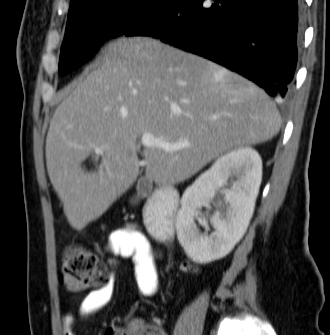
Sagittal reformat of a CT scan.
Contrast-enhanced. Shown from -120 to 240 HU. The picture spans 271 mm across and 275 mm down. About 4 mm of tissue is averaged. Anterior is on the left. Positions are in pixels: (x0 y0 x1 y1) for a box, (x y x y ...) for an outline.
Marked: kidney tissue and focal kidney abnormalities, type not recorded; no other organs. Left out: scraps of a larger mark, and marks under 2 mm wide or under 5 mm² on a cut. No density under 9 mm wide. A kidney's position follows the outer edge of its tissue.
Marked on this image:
Right kidney tissue: outline (241 148 248 148 256 151 262 160 262 178 258 189 258 194 256 197 252 217 243 236 229 254 224 258 200 264 193 261 187 255 176 232 176 216 180 210 182 196 190 185 193 184 220 157 231 151).
No focal lesion is recorded in the right kidney on this cut.